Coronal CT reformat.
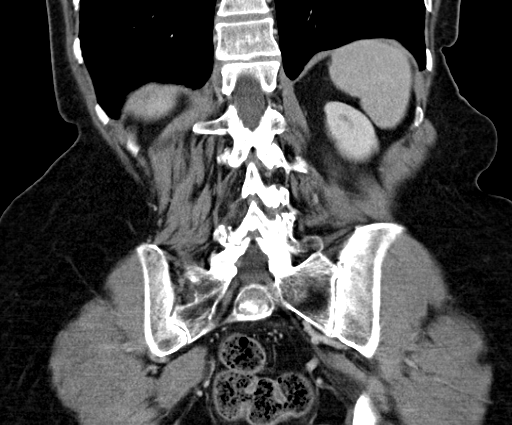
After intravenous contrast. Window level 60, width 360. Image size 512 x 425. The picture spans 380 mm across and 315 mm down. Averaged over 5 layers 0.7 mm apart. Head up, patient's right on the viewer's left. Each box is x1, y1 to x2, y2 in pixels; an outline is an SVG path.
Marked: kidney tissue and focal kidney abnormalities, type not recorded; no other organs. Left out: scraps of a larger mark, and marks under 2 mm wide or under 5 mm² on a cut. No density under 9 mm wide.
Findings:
No right kidney on this image. The left renal parenchyma is at x1=323 y1=99 x2=379 y2=162.
No focal abnormality is marked in the left kidney on this image.